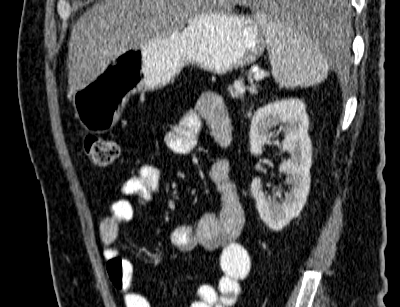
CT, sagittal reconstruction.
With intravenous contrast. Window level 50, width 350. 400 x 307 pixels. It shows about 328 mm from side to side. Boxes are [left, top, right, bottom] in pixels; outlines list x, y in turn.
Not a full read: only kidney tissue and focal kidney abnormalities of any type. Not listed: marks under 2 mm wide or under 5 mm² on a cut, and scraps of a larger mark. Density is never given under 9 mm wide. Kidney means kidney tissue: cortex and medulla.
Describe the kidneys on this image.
The left renal parenchyma is at [248, 97, 314, 234].
No focal lesion is recorded in the left kidney on this cut.